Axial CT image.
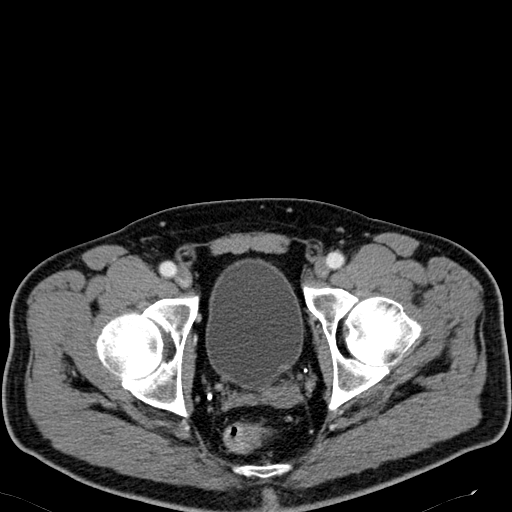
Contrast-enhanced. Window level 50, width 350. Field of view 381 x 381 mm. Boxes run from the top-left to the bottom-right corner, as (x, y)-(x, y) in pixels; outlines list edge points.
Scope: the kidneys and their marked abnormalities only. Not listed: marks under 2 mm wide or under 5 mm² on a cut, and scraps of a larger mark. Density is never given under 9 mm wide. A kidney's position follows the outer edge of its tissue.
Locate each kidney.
The slice lies below the level of the kidneys, by about 19 cm; no kidney tissue is cut.
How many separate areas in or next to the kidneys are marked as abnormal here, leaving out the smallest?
None.